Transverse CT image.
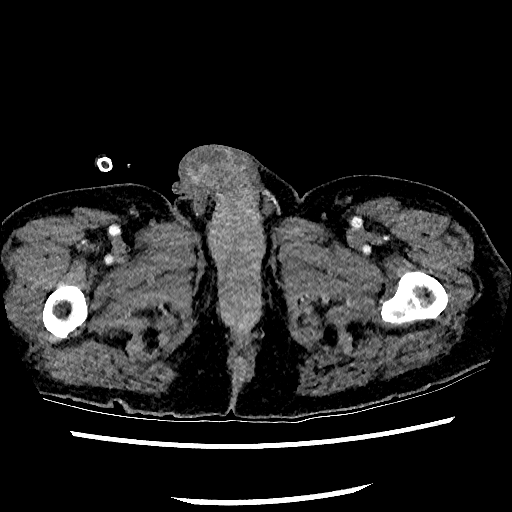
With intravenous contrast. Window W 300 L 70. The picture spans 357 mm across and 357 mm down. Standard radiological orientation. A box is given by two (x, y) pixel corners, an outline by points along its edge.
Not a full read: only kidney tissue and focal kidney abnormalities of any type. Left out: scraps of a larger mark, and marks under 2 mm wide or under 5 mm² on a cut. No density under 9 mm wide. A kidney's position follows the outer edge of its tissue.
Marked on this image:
No kidney is on this slice, which lies roughly 18 cm below the level of the kidneys.